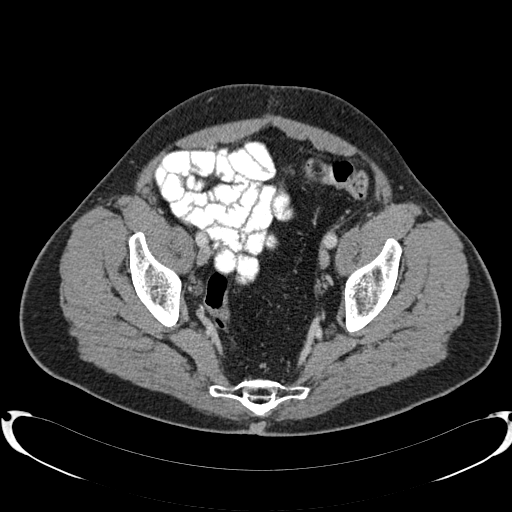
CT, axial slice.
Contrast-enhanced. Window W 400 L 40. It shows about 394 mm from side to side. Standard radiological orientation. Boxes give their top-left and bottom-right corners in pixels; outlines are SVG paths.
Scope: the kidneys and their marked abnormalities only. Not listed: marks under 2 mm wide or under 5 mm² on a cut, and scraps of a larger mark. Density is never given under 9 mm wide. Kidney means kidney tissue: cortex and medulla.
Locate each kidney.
This slice is roughly 13 cm below the level of the kidneys and shows no kidney.
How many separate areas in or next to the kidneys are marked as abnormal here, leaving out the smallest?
None.